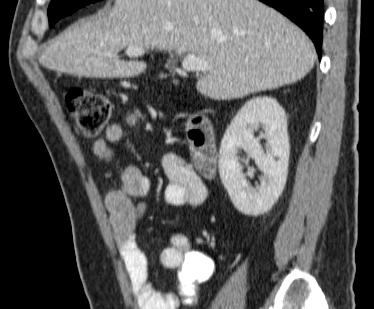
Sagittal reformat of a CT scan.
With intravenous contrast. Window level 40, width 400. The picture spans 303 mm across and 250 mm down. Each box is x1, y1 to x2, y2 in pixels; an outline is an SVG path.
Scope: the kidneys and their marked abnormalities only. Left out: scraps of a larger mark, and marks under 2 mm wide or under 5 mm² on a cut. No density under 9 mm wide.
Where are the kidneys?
Right kidney tissue: outline M252 98H273L277 102L285 113L289 141V169L285 181V186L276 202L272 205V207L262 215H259L257 217L245 215L234 206L233 201L230 199L229 194L225 189L223 181L220 178L218 163V154L221 147V142L224 138V135L226 134L227 129L236 113L242 108L246 102H248Z.
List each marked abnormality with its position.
- 6 by 4 mm abnormality of the right kidney, posterior middle third, at x1=273 y1=154 x2=281 y2=163.